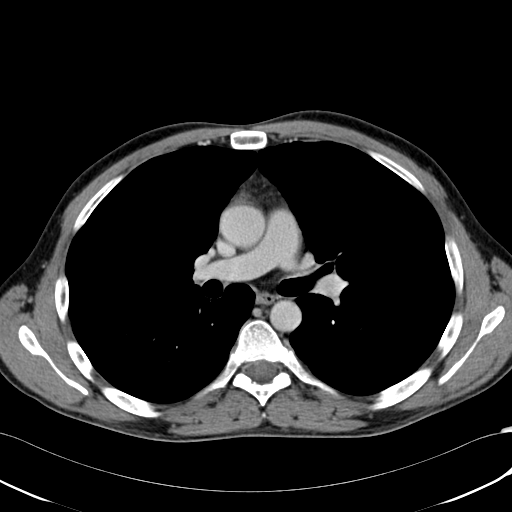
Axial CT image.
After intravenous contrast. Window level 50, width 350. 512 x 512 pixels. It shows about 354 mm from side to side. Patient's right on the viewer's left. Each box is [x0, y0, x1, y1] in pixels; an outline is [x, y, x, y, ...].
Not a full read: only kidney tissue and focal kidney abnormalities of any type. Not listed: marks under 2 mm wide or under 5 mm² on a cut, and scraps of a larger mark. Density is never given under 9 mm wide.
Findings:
This slice is roughly 17 cm above the level of the kidneys and shows no kidney.